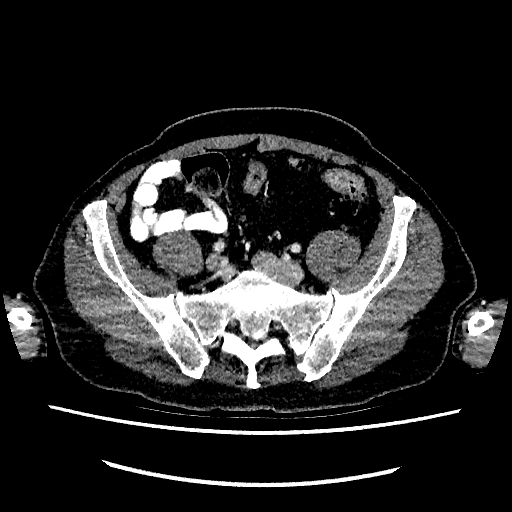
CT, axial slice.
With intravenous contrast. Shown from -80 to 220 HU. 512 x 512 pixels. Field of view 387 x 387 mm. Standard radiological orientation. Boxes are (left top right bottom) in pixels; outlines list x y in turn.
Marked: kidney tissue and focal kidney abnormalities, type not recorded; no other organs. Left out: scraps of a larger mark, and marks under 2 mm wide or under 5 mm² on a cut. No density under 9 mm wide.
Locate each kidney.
The slice lies below the level of the kidney, by about 9 cm; no kidney tissue is cut.
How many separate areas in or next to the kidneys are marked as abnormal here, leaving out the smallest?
None.